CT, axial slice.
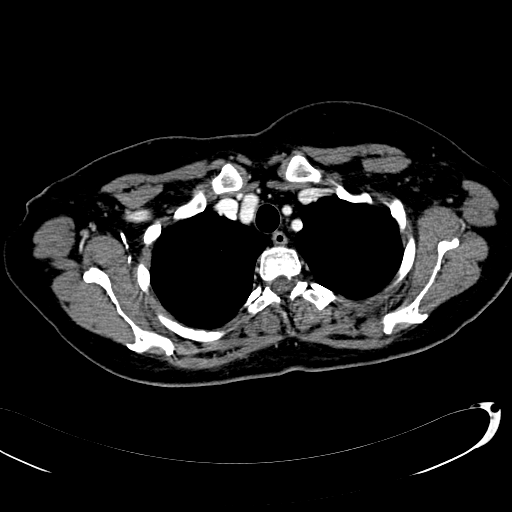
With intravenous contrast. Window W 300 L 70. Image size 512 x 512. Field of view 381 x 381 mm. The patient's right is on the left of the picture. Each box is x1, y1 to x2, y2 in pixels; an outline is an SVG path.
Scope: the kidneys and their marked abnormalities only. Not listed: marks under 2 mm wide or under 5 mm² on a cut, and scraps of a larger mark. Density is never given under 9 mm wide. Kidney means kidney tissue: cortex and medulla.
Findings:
The slice lies above the level of the kidneys, by roughly 24 cm; no kidney tissue is cut.